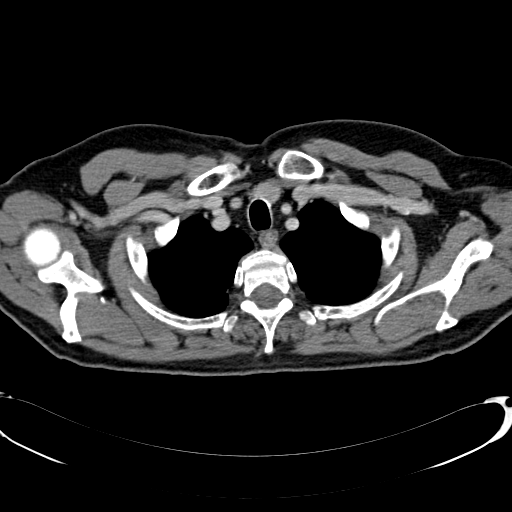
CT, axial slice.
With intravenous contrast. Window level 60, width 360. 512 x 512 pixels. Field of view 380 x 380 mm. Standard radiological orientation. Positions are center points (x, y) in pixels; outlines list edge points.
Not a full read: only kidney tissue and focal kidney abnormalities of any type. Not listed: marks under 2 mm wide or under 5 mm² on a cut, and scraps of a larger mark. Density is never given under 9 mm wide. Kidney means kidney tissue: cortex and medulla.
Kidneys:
No kidney is on this slice, which lies about 23 cm above the level of the kidneys.